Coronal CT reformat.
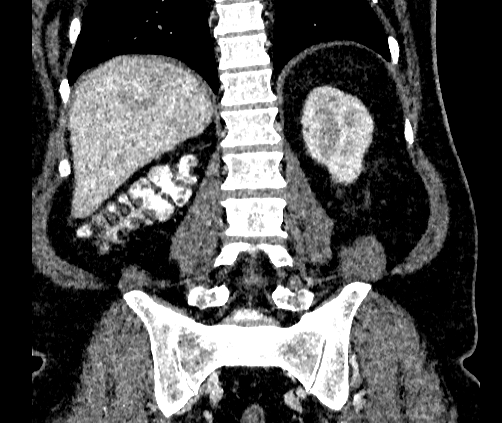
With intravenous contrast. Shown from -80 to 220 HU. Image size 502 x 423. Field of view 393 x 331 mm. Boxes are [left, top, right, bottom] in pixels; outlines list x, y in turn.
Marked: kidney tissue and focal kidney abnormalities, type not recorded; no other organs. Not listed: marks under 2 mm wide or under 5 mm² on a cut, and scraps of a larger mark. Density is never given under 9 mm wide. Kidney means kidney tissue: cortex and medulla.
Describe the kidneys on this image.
No right kidney on this image. The left renal parenchyma is at [301, 85, 373, 184].
No focal abnormality is marked in the left kidney on this image.